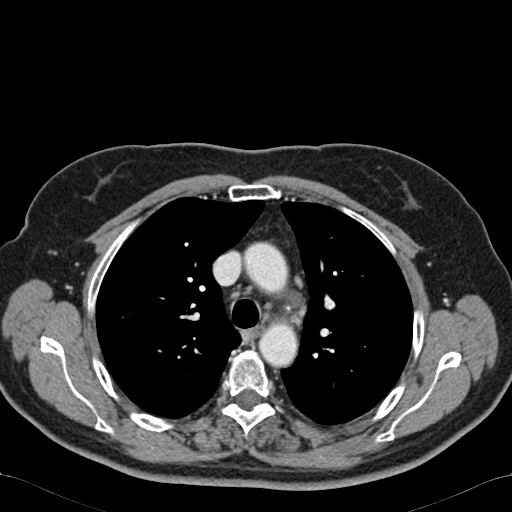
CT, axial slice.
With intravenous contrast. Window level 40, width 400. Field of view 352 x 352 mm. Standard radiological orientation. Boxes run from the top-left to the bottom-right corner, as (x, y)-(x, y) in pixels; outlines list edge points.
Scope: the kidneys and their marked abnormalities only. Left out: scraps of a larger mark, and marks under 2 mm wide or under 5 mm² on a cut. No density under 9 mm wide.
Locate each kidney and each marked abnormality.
This slice is roughly 18 cm above the level of the kidney and shows no kidney.